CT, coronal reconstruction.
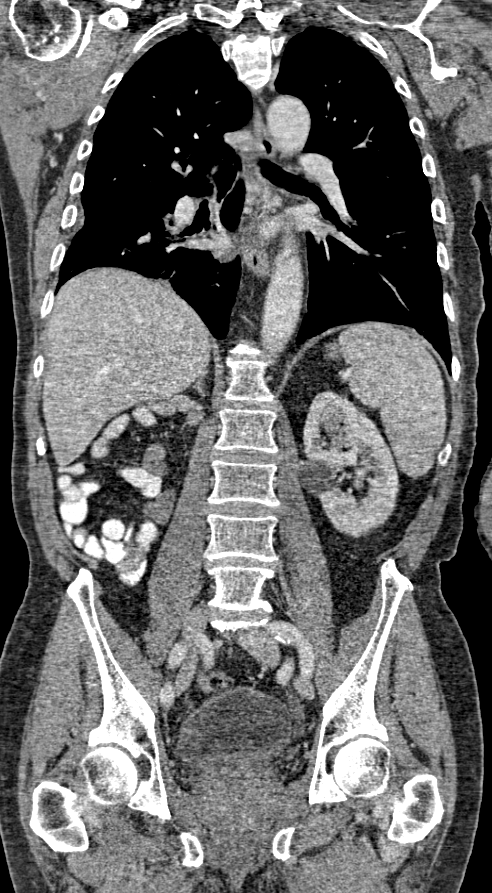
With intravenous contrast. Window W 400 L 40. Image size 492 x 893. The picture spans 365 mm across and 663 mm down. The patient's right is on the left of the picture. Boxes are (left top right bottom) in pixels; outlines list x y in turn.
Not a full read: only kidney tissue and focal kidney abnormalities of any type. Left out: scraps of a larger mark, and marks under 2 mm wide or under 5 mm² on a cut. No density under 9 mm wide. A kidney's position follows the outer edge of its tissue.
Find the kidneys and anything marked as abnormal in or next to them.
No right kidney on this image. Left kidney tissue: outline (328 391 348 400 375 425 384 442 390 449 399 479 395 506 389 519 366 535 354 536 337 529 331 523 322 503 316 496 332 488 335 484 335 481 333 474 326 462 318 459 307 459 305 451 305 427 313 400 317 395).
[{"finding": "focal abnormality", "kidney": "left", "site": "medial middle third", "size": "3.0 x 2.6 cm", "density": "about -10 HU inside, lower than the kidney tissue beside it (about 95 HU)", "location": "(296 457 336 496)"}]